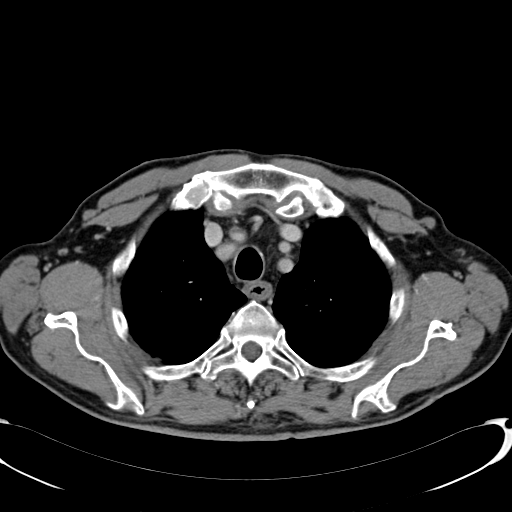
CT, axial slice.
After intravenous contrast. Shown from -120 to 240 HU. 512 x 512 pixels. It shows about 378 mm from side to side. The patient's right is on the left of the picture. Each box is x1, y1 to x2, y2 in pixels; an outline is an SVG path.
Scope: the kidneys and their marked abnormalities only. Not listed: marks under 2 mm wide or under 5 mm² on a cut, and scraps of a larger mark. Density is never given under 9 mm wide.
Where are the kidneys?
This slice is roughly 27 cm above the level of the kidneys and shows no kidney.
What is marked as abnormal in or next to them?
None.